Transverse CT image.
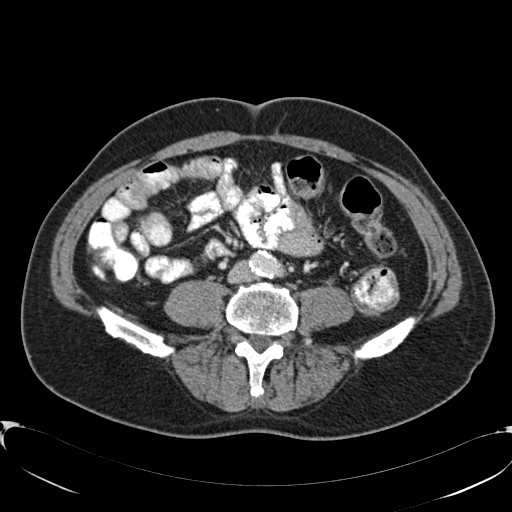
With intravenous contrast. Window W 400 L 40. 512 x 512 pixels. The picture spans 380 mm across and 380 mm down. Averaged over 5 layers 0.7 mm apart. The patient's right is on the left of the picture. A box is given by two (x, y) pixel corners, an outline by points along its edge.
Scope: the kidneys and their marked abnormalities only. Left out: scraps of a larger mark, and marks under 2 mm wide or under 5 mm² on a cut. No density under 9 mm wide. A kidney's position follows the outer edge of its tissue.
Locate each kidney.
No kidney is on this slice, which lies roughly 3 cm below the level of the kidney.
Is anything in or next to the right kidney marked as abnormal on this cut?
No.
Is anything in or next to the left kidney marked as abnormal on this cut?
No.